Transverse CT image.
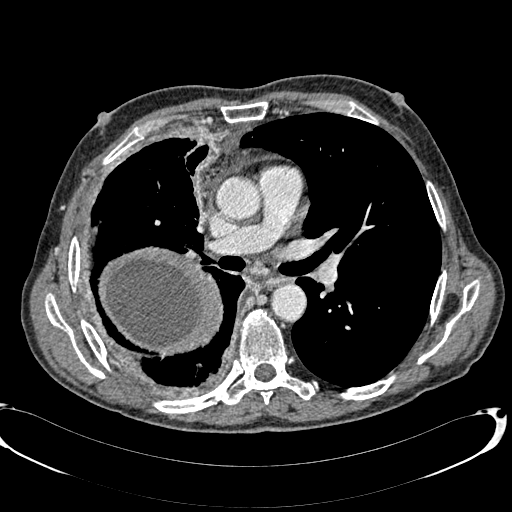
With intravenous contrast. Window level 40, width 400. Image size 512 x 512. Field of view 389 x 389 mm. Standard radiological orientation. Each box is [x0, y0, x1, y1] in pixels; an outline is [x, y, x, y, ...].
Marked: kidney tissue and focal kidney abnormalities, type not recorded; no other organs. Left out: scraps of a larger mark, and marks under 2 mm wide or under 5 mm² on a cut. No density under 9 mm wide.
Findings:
This slice is roughly 15 cm above the level of the kidney and shows no kidney.